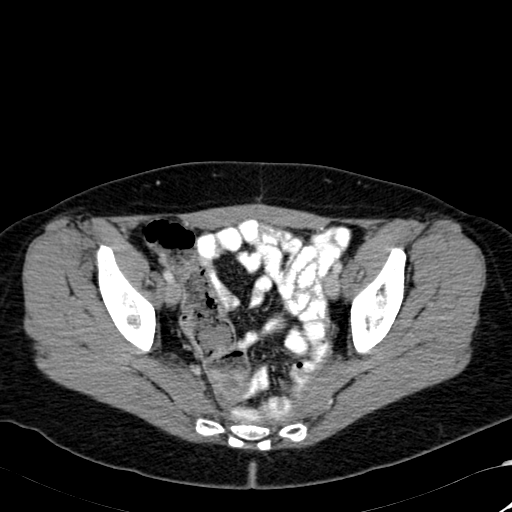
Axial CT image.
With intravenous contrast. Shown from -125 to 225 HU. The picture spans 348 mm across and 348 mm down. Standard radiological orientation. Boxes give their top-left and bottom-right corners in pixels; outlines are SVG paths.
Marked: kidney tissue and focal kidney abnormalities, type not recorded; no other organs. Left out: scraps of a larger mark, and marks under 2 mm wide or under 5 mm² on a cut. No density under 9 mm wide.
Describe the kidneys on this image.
No kidney is on this slice, which lies about 9 cm below the level of the kidneys.